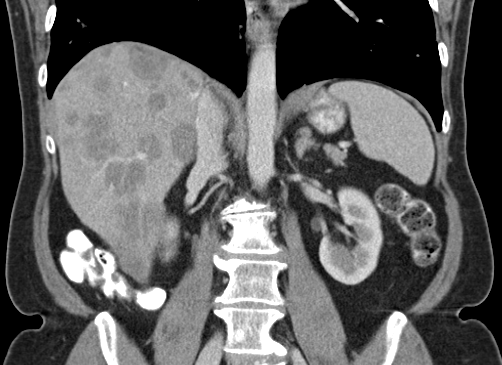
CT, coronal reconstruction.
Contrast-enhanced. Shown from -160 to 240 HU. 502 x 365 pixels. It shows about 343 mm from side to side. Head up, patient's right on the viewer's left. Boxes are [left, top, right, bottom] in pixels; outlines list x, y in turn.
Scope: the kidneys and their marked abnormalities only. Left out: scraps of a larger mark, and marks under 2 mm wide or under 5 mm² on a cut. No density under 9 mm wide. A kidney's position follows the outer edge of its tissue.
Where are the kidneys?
The right renal parenchyma is at [165, 222, 179, 259]. The left renal parenchyma is at [317, 185, 384, 288].
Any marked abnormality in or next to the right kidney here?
No. The right kidney shows no marked lesion here.
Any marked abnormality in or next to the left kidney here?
No. No lesion is recorded in the left kidney on this cut.